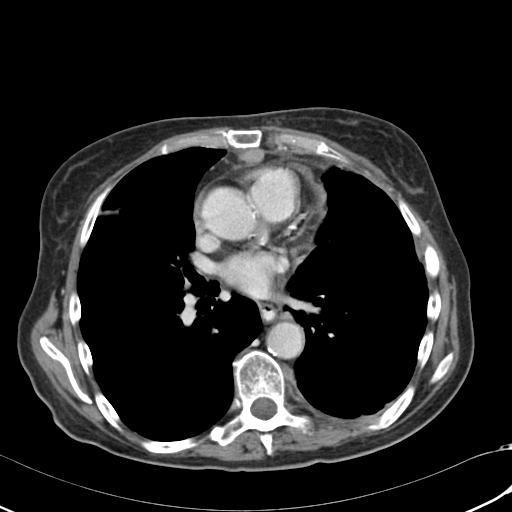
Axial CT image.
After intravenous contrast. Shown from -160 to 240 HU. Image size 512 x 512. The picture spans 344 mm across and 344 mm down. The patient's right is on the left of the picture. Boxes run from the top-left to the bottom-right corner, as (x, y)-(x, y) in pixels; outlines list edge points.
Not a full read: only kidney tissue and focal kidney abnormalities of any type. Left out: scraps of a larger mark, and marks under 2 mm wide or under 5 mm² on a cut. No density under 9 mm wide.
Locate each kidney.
The slice lies above the level of the kidneys, by about 11 cm; no kidney tissue is cut.
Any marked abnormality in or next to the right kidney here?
No.
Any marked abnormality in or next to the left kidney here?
No.